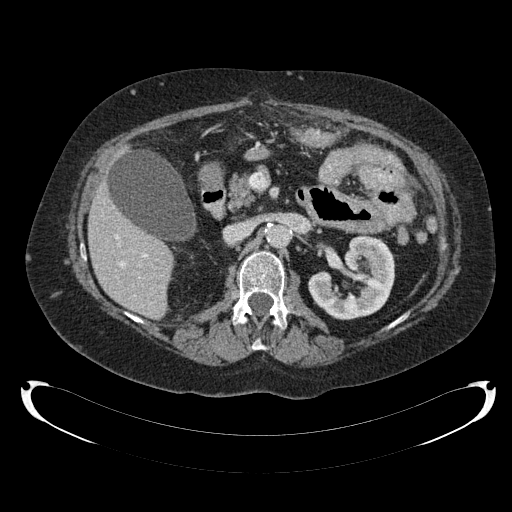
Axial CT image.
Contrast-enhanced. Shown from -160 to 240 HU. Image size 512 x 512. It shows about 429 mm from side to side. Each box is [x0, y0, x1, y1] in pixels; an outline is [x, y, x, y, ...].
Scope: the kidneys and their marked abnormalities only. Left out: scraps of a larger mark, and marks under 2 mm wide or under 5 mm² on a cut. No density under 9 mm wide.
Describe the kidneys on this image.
The right renal fossa holds no kidney. Left kidney tissue: outline [359, 236, 368, 236, 369, 238, 375, 238, 380, 240, 389, 248, 394, 258, 394, 283, 391, 287, 387, 301, 375, 313, 366, 316, 361, 316, 351, 320, 337, 319, 336, 317, 329, 315, 324, 309, 317, 306, 309, 291, 309, 279, 314, 274, 325, 271, 331, 276, 333, 293, 335, 295, 337, 295, 342, 300, 345, 300, 350, 295, 357, 297, 364, 287, 363, 279, 370, 275, 370, 270, 364, 258, 363, 258, 359, 262, 358, 271, 351, 270, 346, 264, 346, 253, 348, 251, 348, 248, 350, 247, 350, 242, 353, 239, 358, 238], at the level of its interpolar region.
- Area marked in the left renal sinus, at [339, 278, 353, 291]; only its edge is cut here; possibly part of the collecting system rather than a lesion.